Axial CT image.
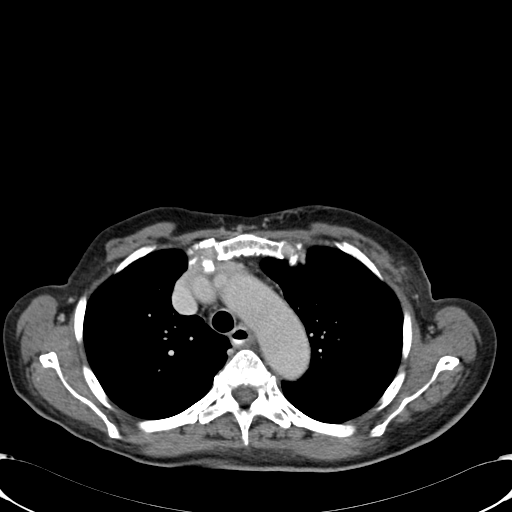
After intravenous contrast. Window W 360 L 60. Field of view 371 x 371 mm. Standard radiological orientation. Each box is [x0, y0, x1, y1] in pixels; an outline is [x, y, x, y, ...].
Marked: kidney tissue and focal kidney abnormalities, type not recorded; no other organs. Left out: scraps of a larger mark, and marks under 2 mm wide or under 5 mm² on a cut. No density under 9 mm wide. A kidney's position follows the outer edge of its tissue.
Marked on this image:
No kidney is on this slice, which lies roughly 23 cm above the level of the kidneys.